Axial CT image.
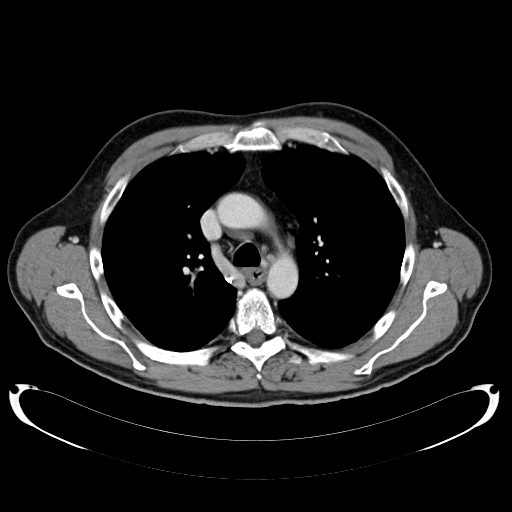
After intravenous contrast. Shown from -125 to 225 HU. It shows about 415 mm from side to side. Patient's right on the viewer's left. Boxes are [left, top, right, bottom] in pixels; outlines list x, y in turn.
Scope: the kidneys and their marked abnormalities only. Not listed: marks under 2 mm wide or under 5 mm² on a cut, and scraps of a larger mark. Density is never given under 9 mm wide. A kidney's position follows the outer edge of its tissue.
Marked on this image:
This slice is about 17 cm above the level of the kidneys and shows no kidney.